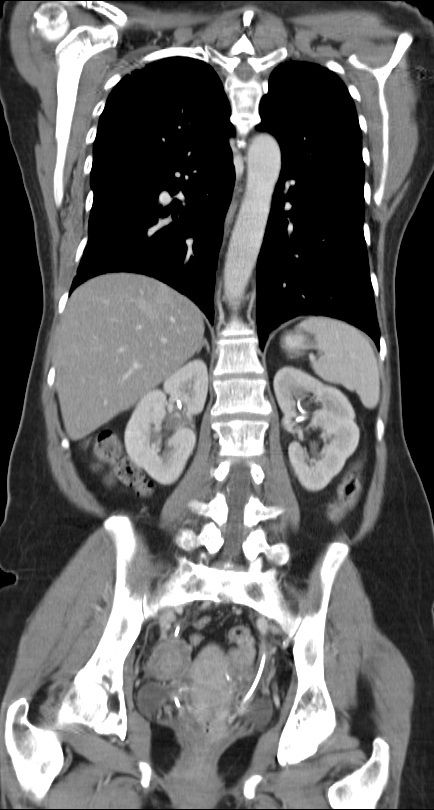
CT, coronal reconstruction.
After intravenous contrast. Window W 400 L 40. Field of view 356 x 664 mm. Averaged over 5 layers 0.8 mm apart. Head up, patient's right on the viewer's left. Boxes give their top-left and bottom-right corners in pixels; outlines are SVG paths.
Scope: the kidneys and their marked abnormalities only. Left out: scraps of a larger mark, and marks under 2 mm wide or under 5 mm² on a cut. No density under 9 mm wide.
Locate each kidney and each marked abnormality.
Right kidney tissue: x1=123 y1=358 x2=210 y2=486. Left kidney x1=272 y1=365 x2=362 y2=493.
No abnormality is recorded in either kidney on this cut.